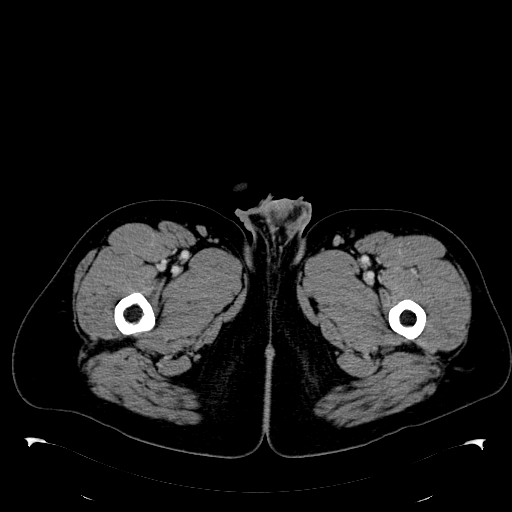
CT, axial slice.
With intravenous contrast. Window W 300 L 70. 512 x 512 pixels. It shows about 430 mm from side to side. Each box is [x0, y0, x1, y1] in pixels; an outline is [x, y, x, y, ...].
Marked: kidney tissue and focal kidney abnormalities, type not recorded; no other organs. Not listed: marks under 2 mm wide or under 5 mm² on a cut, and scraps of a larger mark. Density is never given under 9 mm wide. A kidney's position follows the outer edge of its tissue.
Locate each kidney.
This slice is roughly 30 cm below the level of the kidneys and shows no kidney.
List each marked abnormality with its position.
None.